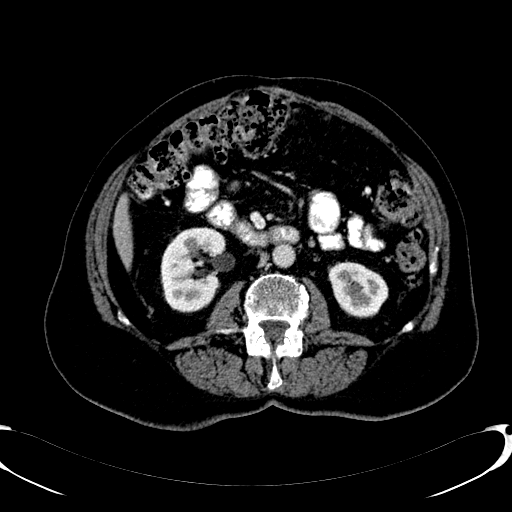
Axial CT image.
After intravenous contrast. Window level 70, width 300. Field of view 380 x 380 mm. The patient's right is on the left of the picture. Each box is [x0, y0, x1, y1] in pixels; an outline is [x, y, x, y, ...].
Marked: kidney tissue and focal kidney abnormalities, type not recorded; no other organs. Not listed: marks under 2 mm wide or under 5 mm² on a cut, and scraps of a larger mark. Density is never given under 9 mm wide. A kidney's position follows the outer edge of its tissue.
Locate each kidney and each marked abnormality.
Right kidney [159, 226, 227, 314], cut through its mid portion. The left renal parenchyma is at [327, 260, 390, 320], at the level of its lower pole.
No focal abnormality is marked in either kidney on this image.